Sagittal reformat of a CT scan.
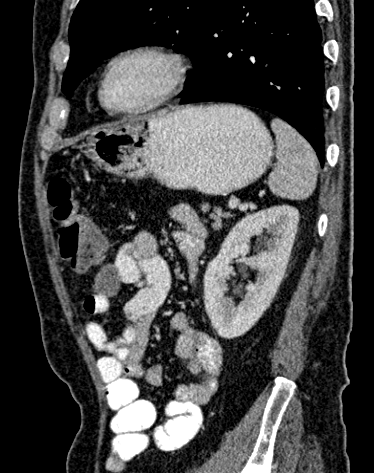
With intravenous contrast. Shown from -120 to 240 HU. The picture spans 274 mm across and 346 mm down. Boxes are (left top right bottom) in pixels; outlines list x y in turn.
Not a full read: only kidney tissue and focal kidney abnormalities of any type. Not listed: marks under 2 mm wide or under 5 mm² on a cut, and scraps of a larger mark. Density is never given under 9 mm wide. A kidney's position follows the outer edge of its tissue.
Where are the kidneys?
Left kidney tissue: outline (278 205 290 205 297 209 300 213 300 220 295 242 290 253 290 258 285 270 283 280 272 298 269 307 248 331 236 338 222 338 217 334 205 311 203 278 206 268 218 254 223 241 226 239 229 232 243 218 257 211).
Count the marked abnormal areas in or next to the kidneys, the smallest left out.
None.
No lesion is recorded in the left kidney on this cut.